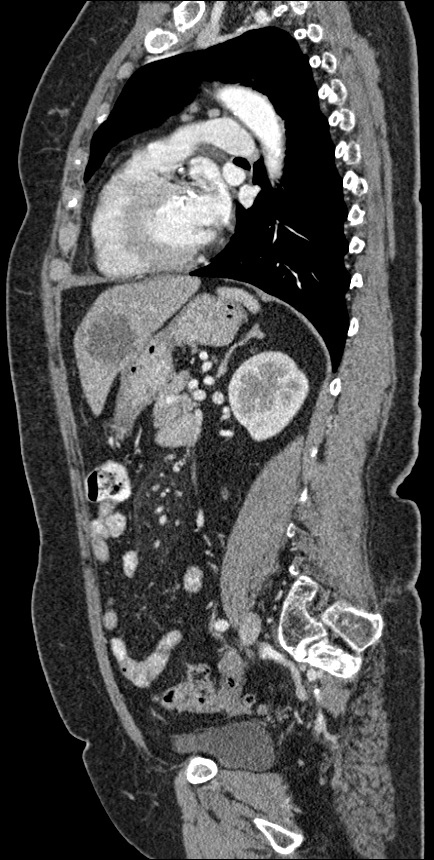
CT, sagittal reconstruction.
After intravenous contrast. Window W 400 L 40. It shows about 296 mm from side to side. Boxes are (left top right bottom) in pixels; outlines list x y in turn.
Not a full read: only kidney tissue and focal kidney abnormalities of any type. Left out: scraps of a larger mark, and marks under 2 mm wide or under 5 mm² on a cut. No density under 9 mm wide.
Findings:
Left kidney tissue: (227 349 310 444).